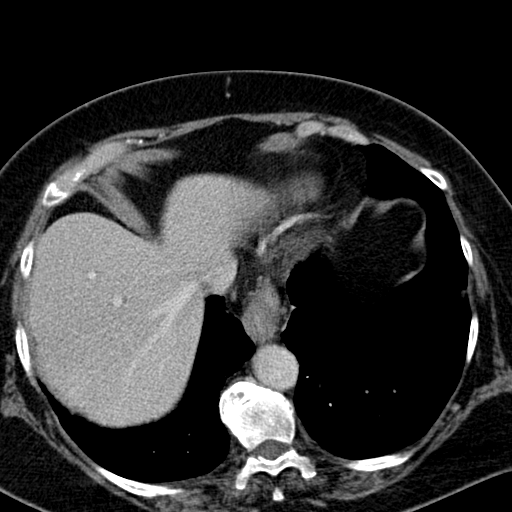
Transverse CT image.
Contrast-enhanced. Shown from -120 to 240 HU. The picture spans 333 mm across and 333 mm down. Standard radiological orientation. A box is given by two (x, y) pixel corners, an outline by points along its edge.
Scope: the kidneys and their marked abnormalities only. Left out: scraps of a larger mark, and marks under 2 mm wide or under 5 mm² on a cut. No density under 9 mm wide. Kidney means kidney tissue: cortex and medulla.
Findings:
The slice lies above the level of the kidneys, by roughly 5 cm; no kidney tissue is cut.